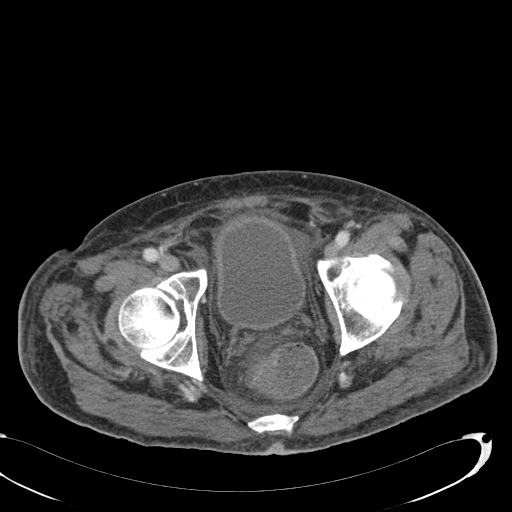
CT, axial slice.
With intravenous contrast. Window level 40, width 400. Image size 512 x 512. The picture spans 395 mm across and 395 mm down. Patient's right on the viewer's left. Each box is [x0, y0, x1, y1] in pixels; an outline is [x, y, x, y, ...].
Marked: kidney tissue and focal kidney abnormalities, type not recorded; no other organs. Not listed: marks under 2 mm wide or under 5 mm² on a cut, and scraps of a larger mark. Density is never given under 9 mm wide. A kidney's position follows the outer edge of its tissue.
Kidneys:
No kidney is on this slice, which lies about 11 cm below the level of the kidneys.